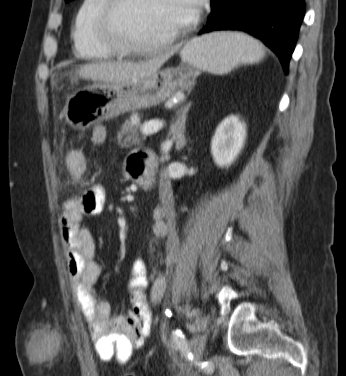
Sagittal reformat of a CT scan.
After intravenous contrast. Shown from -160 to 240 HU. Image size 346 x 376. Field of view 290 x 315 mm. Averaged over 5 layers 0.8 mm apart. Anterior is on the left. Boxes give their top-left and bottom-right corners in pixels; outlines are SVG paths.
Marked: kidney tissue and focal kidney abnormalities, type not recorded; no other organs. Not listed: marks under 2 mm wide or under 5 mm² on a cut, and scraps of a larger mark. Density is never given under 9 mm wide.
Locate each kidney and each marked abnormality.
Left kidney tissue: outline M229 115H237L244 121L246 125V138L245 143L236 159L227 167H220L215 163L212 157L211 140L217 126L224 118Z.
No focal abnormality is marked in the left kidney on this image.